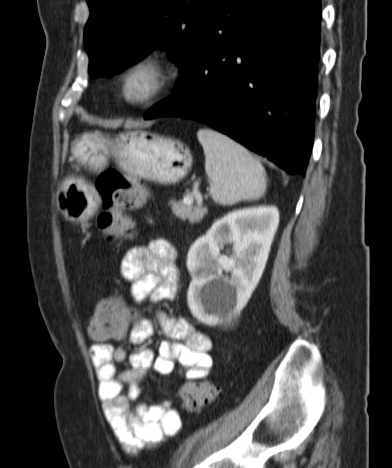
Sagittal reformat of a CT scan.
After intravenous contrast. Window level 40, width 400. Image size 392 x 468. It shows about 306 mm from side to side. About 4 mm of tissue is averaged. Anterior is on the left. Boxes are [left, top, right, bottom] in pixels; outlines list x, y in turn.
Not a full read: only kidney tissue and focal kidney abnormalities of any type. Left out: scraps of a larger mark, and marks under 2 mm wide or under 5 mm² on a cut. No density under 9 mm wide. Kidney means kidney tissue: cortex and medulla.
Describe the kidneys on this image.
Left kidney tissue: outline [258, 206, 274, 206, 277, 208, 279, 212, 279, 224, 272, 245, 270, 247, 268, 259, 265, 264, 261, 278, 244, 309, 239, 314, 235, 313, 237, 304, 237, 291, 235, 287, 228, 282, 229, 273, 227, 271, 225, 271, 222, 277, 216, 277, 209, 280, 201, 287, 199, 291, 199, 300, 204, 311, 209, 315, 215, 315, 219, 317, 219, 322, 218, 324, 213, 325, 204, 324, 200, 322, 191, 312, 187, 302, 187, 294, 191, 282, 191, 278, 187, 269, 187, 254, 196, 239, 205, 234, 213, 225, 213, 223, 218, 219, 229, 212, 238, 209].
8 x 4 mm focal abnormality of the left kidney, anterior part, at [195, 266, 206, 277]. The left kidney has a focal abnormality of 40 x 30 mm, lower pole, outline [215, 277, 228, 279, 227, 281, 235, 286, 237, 290, 237, 305, 235, 312, 238, 314, 238, 319, 232, 326, 226, 328, 220, 324, 218, 317, 206, 314, 199, 301, 198, 293, 201, 286, 208, 280]; about 15 HU inside, hypodense to the adjacent parenchyma (125 HU). Focal abnormality of the left kidney, anterior part, 8 x 8 mm, at [219, 223, 231, 235].
Summary: three marked focal abnormalities, the largest 40 x 30 mm on the left.